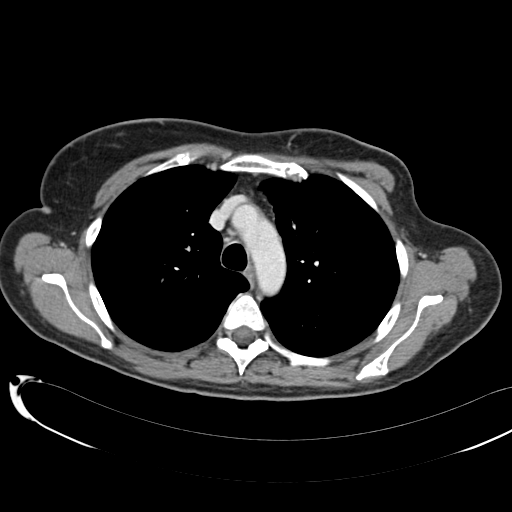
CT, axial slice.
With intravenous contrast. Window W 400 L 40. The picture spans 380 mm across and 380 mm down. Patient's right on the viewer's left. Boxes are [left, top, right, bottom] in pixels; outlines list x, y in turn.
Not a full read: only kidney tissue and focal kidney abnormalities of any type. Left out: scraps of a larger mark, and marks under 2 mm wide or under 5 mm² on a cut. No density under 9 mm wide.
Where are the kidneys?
The slice lies above the level of the kidneys, by roughly 18 cm; no kidney tissue is cut.
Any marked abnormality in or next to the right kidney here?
No.
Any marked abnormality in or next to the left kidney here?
No.